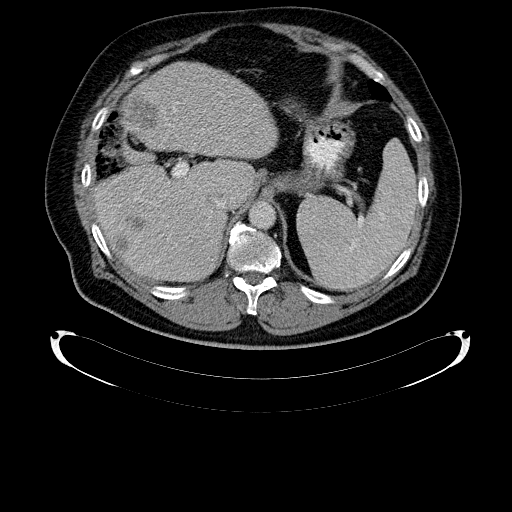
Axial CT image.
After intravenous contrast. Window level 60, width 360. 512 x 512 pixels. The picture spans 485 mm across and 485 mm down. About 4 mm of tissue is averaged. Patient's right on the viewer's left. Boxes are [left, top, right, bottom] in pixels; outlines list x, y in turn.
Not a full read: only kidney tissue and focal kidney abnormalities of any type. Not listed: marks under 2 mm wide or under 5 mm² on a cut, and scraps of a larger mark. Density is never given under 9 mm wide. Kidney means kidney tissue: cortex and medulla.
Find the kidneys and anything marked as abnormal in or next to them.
No kidney is on this slice, which lies less than 3 cm above the level of the kidneys.